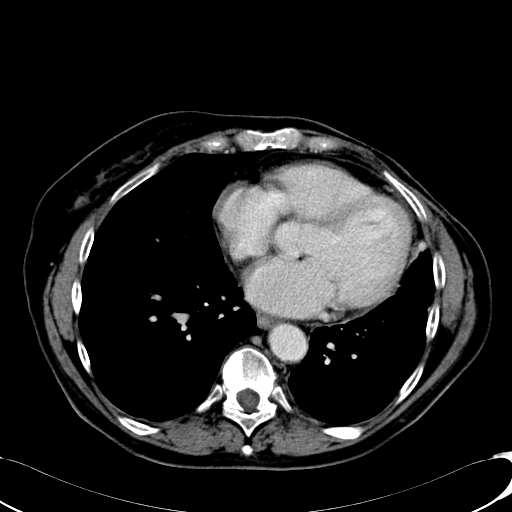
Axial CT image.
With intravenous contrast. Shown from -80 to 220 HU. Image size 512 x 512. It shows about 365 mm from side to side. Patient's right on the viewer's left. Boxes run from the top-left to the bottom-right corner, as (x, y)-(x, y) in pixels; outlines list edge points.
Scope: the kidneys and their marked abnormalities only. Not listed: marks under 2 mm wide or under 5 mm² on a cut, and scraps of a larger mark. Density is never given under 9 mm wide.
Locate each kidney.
This slice is about 7 cm above the level of the kidneys and shows no kidney.
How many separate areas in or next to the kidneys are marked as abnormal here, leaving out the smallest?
None.